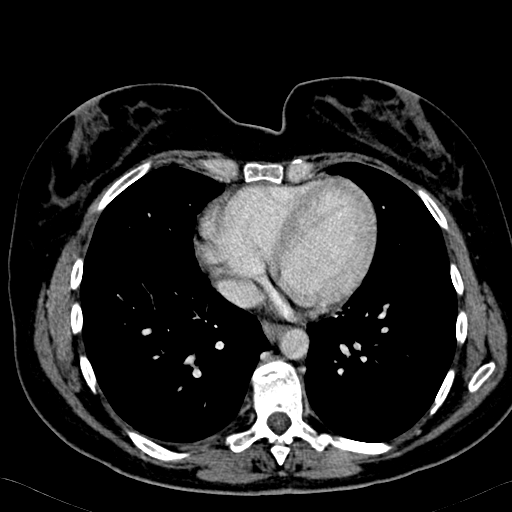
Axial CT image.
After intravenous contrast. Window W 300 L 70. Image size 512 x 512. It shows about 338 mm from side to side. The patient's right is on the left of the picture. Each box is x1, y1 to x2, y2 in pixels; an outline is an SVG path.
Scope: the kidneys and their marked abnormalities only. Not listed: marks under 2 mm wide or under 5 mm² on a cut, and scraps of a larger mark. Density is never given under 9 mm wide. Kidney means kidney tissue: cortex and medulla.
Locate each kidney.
No kidney is on this slice, which lies about 6 cm above the level of the kidneys.
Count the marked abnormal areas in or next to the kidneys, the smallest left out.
None.